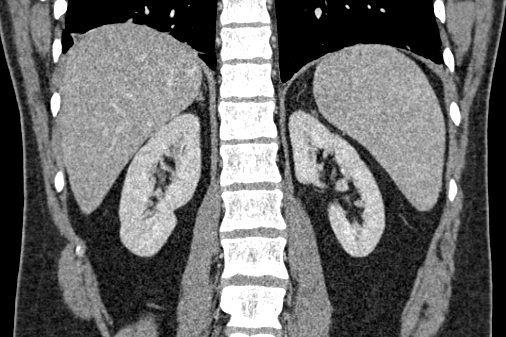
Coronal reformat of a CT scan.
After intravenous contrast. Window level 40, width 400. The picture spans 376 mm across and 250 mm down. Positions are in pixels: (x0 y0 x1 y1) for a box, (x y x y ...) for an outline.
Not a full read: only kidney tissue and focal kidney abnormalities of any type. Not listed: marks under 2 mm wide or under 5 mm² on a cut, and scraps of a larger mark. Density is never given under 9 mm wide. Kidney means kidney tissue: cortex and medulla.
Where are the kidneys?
Right kidney (117 110 203 259). Left kidney tissue: (287 110 387 259).
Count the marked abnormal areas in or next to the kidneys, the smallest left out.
None.
No focal abnormality is marked in either kidney on this image.